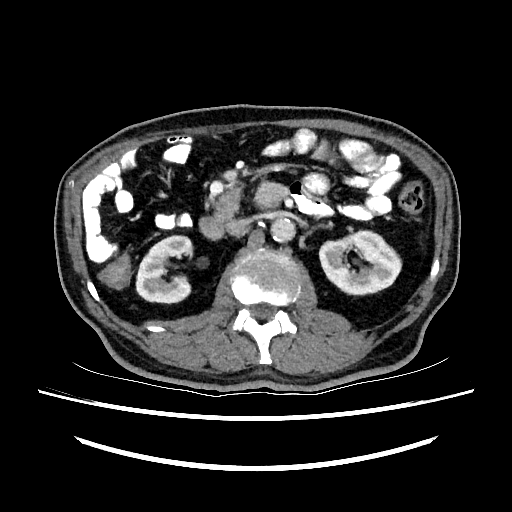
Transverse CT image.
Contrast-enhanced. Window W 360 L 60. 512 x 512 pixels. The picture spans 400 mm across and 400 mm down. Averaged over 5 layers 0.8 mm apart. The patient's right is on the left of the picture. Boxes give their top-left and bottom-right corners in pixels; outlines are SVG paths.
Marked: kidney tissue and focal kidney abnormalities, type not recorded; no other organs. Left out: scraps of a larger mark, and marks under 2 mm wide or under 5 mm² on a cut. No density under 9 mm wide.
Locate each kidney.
Right kidney tissue: outline M174 235H187L192 241V250L184 255L172 256L167 260L163 272V279L165 282L168 283L172 280V277L174 275L183 274L187 277V280L191 284V294L180 303L170 304L148 302L139 295L136 289V279L139 264L141 263L145 254L151 247Z. Left kidney tissue: outline M359 230H371V232H376L380 234L393 247L400 258L401 273L397 277L395 283L385 290L369 295L351 296L339 291L334 284H332L326 277L321 266L319 252L321 245L324 242L340 240Z.
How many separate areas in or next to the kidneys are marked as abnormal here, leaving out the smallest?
None.
No focal abnormality is marked in either kidney on this image.